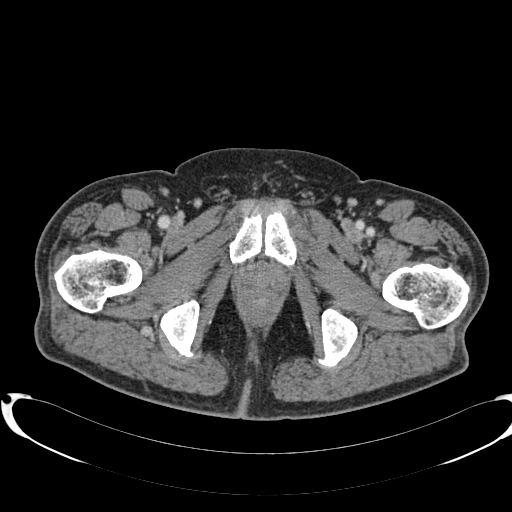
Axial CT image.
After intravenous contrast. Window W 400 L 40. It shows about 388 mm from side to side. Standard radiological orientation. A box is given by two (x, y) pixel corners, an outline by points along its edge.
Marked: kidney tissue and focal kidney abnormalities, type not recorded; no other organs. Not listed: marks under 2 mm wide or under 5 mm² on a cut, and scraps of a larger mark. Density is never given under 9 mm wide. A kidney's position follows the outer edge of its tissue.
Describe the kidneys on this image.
The slice lies below the level of the kidneys, by roughly 19 cm; no kidney tissue is cut.